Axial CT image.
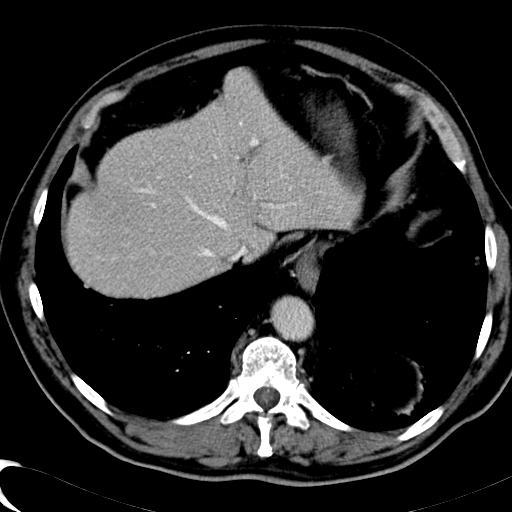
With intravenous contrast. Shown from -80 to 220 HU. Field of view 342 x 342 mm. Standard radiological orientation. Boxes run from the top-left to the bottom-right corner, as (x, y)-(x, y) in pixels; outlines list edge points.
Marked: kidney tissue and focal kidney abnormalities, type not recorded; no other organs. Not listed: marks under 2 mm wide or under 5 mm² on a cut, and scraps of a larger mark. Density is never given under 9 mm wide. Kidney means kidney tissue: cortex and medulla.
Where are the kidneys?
The slice lies above the level of the kidneys, by about 5 cm; no kidney tissue is cut.
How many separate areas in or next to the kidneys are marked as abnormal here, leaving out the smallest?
None.